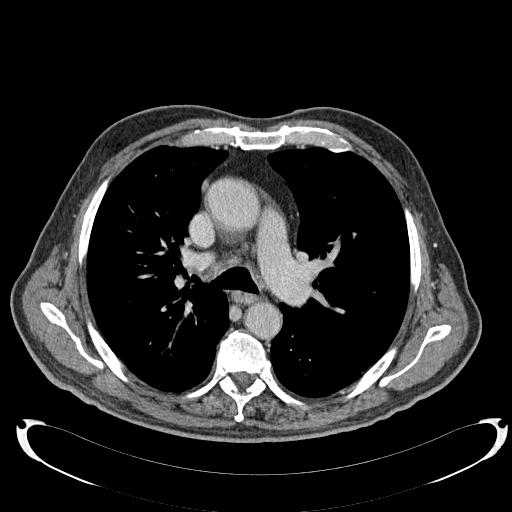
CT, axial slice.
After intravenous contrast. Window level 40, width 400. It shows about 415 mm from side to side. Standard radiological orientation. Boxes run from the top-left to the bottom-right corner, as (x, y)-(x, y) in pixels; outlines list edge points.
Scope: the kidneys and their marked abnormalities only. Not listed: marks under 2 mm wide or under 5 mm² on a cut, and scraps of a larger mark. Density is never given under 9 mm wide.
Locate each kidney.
No kidney is on this slice, which lies roughly 20 cm above the level of the kidneys.
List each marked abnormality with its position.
None.